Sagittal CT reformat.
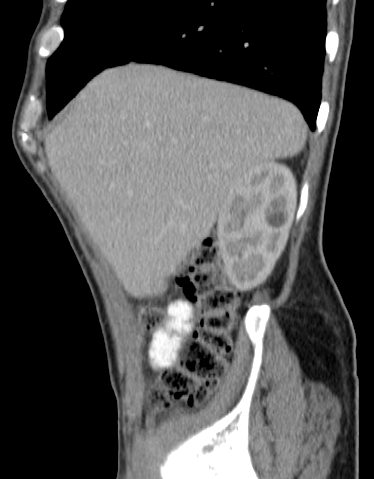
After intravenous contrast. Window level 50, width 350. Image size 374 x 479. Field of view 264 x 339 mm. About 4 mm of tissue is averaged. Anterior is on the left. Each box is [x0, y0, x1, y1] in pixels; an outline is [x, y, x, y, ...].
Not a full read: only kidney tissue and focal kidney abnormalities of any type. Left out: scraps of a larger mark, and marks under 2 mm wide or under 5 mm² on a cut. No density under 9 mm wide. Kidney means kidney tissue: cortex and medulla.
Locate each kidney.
The right renal parenchyma is at [216, 160, 299, 293].
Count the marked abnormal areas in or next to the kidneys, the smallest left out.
One.
- 14 x 12 mm abnormality of the right kidney, posterior interpolar region, at [265, 209, 287, 228]; attenuation near 15 HU, close to water in density, hypodense to the adjacent parenchyma (105 HU).